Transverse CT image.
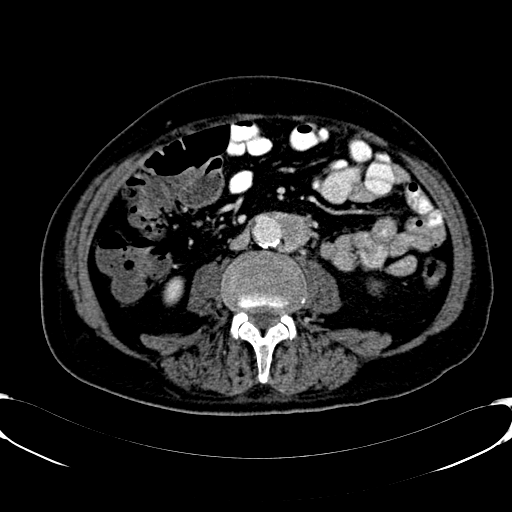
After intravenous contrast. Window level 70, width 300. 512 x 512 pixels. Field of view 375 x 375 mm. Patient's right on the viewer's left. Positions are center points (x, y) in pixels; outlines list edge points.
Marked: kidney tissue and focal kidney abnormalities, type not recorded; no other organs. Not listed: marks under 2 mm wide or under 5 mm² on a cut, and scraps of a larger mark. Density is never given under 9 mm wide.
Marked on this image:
Right kidney tissue: outline (174, 277) (181, 277) (183, 279) (183, 294) (179, 298) (179, 300) (176, 304) (169, 305) (164, 302) (163, 293) (168, 282), cut through its lower pole. This cut lies at the very end of the left kidney.
No lesion is recorded in the right kidney on this cut.